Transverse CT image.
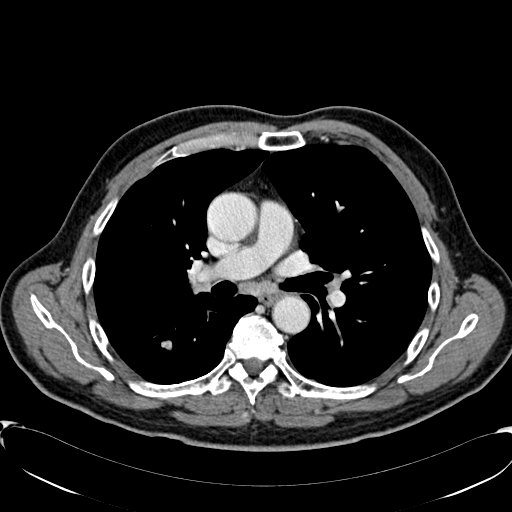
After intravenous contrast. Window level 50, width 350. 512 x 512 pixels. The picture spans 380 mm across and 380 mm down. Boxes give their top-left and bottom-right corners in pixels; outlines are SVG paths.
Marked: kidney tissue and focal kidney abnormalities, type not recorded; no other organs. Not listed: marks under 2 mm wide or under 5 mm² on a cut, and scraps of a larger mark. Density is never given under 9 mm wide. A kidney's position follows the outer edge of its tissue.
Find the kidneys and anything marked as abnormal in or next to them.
This slice is roughly 15 cm above the level of the kidney and shows no kidney.